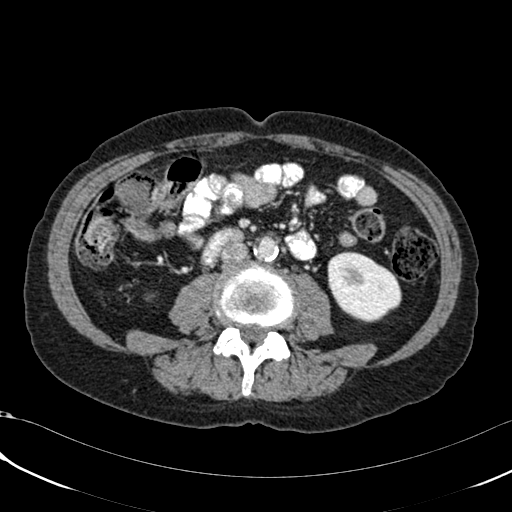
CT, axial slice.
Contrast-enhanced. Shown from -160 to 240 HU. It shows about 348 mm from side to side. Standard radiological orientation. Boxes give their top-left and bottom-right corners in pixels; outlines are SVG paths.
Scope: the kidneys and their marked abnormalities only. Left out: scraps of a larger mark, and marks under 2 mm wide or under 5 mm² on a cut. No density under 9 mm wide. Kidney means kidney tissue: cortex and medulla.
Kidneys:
This cut lies at the very end of the right kidney. The left renal parenchyma is at x1=327 y1=250 x2=402 y2=323; the slice crosses its lower pole.
No focal abnormality is marked in the left kidney on this image.